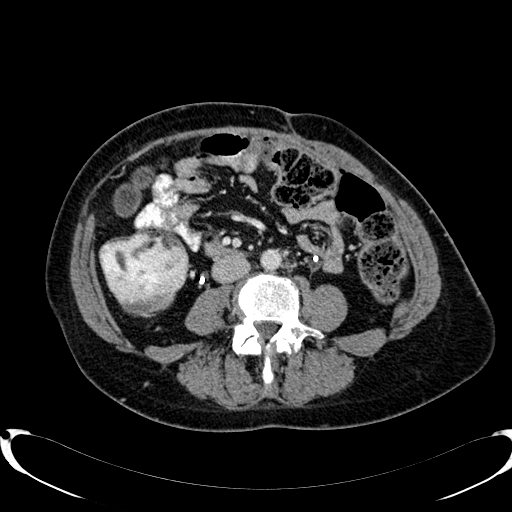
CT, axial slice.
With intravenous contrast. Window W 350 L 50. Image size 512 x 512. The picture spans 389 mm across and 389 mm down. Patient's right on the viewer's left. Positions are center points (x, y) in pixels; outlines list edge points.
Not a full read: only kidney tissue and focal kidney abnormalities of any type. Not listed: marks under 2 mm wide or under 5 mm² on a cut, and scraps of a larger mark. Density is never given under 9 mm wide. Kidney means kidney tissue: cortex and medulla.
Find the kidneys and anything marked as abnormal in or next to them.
No kidney is on this slice, which lies less than 3 cm below the level of the kidneys.